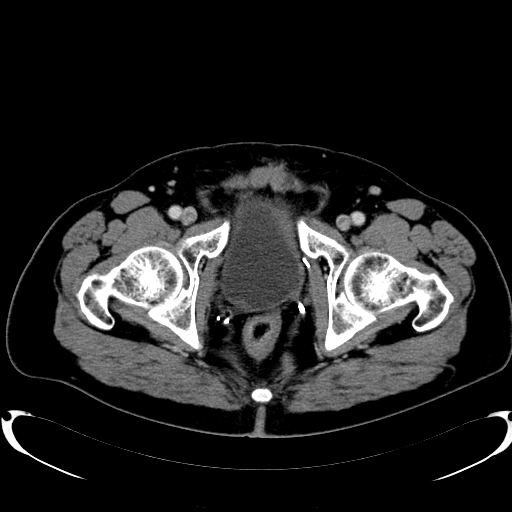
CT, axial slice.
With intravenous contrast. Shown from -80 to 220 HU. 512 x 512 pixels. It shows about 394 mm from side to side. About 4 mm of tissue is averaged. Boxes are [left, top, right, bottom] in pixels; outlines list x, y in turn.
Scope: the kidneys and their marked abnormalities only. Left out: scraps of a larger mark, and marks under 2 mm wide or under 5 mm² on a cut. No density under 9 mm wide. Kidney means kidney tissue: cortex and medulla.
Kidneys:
This slice is roughly 18 cm below the level of the kidneys and shows no kidney.